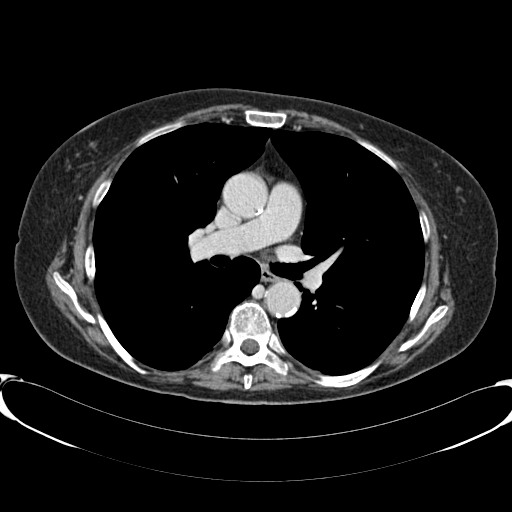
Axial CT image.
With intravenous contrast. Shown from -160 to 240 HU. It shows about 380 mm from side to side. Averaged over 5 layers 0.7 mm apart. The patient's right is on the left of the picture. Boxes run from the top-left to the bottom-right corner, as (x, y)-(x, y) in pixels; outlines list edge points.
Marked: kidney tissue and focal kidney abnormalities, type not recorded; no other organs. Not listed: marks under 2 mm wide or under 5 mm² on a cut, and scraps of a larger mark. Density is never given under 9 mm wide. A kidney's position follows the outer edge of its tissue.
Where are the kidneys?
This slice is about 18 cm above the level of the kidney and shows no kidney.
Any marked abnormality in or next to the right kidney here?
No.
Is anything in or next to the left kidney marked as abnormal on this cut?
No.